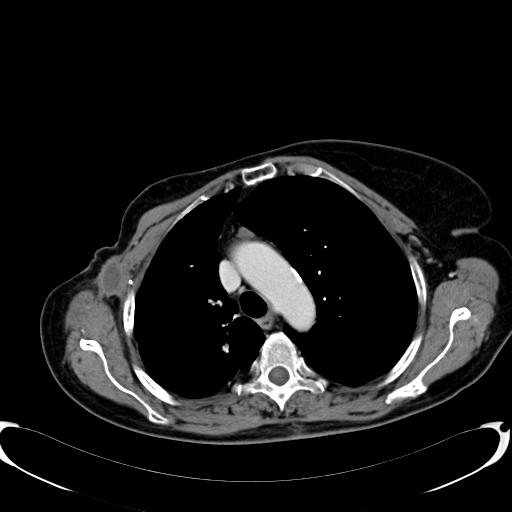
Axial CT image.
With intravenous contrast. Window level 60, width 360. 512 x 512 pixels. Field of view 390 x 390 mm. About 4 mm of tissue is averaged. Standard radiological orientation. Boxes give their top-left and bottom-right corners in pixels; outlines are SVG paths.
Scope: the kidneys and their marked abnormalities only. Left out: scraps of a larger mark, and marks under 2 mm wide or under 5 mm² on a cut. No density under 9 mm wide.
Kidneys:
The slice lies above the level of the kidney, by roughly 20 cm; no kidney tissue is cut.